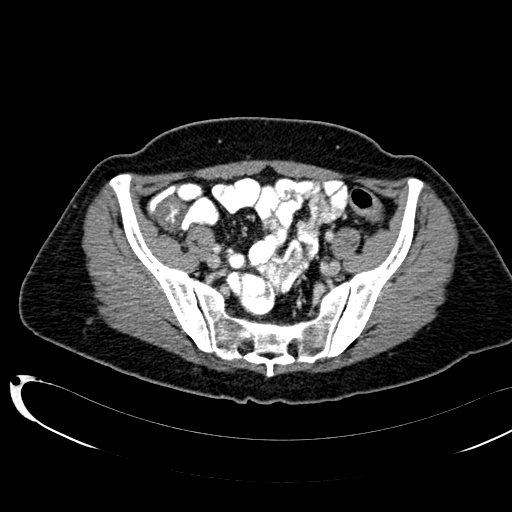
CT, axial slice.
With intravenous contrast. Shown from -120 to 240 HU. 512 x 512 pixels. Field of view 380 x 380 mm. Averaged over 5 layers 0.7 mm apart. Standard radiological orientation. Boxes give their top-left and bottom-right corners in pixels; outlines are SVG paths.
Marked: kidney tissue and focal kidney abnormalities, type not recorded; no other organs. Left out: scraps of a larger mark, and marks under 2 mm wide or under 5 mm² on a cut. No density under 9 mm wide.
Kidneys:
No kidney is on this slice, which lies roughly 9 cm below the level of the kidneys.